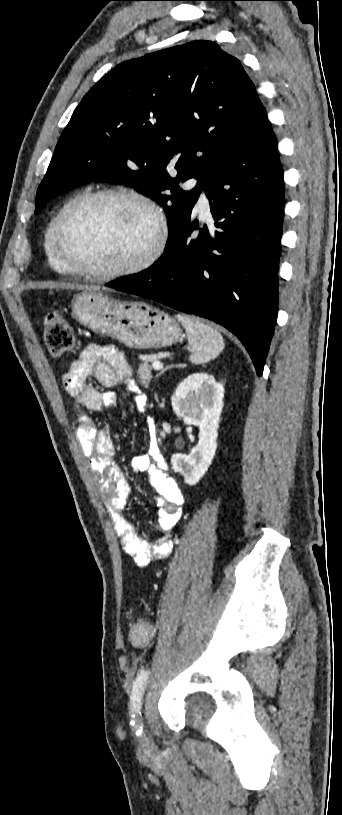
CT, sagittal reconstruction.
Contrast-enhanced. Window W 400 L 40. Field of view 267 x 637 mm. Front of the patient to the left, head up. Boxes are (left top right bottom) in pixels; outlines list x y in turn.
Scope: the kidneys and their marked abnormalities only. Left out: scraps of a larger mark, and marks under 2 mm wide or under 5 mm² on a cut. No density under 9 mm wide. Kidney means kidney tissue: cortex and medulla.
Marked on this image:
Left kidney tissue: (169 371 227 488).
No focal abnormality is recorded in the left kidney on this cut.